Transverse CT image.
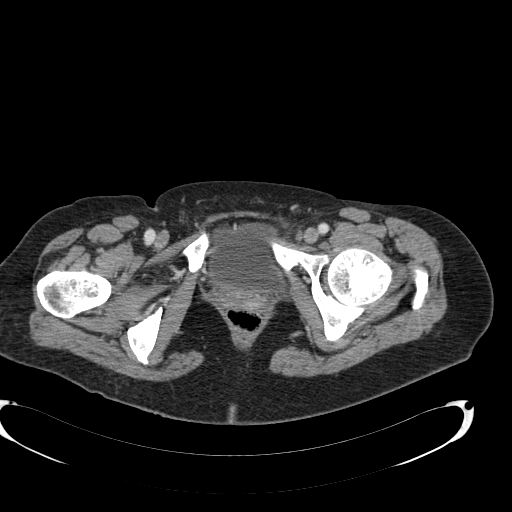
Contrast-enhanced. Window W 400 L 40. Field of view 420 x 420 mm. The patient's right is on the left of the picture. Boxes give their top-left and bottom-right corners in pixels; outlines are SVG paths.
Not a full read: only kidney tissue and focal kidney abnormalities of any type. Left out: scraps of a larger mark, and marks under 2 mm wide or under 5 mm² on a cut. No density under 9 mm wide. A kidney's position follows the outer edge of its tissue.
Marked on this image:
The slice lies below the level of the kidneys, by roughly 20 cm; no kidney tissue is cut.